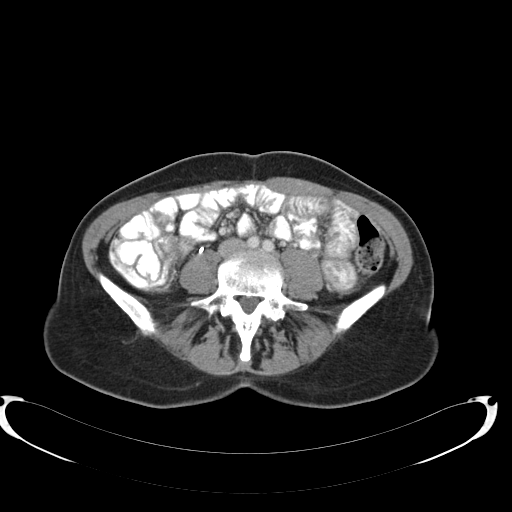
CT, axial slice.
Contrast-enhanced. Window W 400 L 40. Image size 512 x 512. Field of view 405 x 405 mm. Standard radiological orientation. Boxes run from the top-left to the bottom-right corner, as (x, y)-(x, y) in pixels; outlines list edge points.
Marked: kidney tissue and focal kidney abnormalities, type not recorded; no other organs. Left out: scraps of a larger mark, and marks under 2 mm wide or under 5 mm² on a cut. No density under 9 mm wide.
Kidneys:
This slice is about 3 cm below the level of the kidney and shows no kidney.